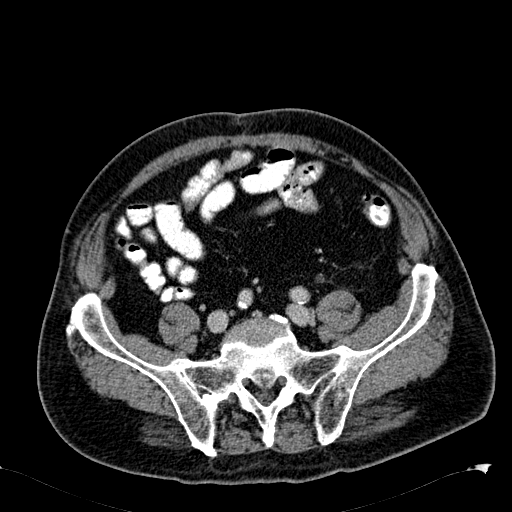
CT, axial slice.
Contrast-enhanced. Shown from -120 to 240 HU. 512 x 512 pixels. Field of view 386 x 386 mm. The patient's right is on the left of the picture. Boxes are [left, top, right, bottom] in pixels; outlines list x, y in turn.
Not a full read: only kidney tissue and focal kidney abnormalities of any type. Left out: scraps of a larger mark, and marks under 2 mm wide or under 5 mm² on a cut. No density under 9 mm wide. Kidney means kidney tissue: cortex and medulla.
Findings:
This slice is roughly 4 cm below the level of the kidney and shows no kidney.